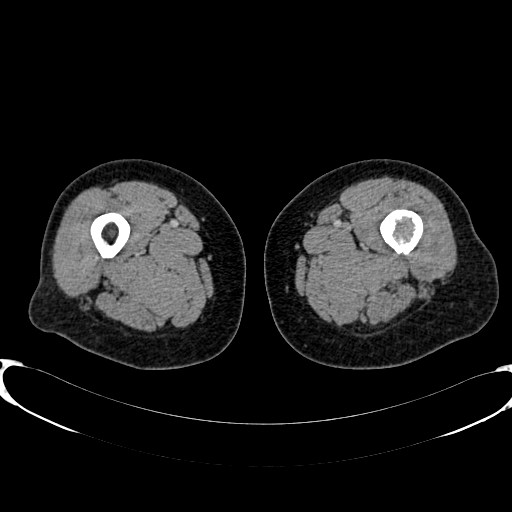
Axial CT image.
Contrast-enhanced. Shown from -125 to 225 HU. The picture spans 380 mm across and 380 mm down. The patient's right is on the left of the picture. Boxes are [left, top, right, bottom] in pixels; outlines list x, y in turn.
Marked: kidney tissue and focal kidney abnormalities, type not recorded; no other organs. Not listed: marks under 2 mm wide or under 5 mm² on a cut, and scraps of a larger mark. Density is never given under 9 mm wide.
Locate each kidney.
This slice is roughly 30 cm below the level of the kidneys and shows no kidney.
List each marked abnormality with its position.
None.